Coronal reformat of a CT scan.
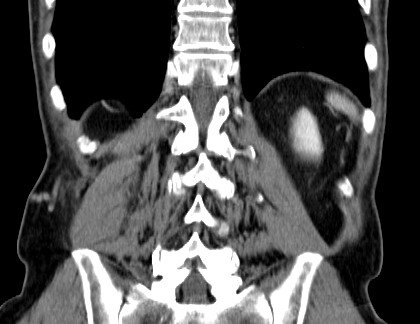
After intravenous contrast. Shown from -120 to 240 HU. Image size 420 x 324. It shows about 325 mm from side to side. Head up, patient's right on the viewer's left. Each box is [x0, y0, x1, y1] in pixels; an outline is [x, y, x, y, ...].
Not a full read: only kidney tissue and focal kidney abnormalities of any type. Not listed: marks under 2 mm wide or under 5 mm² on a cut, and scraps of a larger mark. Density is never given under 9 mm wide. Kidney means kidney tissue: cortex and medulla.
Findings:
No right kidney on this image. Left kidney tissue: outline [300, 110, 307, 110, 312, 114, 316, 122, 317, 128, 320, 134, 322, 149, 321, 153, 318, 156, 305, 154, 300, 150, 298, 150, 295, 145, 293, 127, 294, 121].
The left kidney shows no marked focal lesion here.